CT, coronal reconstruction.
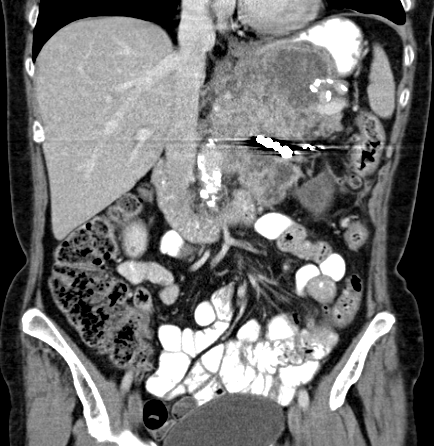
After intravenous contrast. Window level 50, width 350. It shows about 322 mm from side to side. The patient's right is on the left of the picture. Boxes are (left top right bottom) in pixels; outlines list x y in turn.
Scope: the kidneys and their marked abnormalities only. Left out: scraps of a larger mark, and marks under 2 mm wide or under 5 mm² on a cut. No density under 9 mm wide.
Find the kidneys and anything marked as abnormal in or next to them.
The right renal parenchyma is at (123 221 149 258). The left kidney is not seen on this cut.
| Finding and side | Description | Size on this cut | Attenuation | Position |
|---|---|---|---|---|
| abnormality, right kidney | smaller than 5 mm in this plane | - | - | (131 246 136 252) |